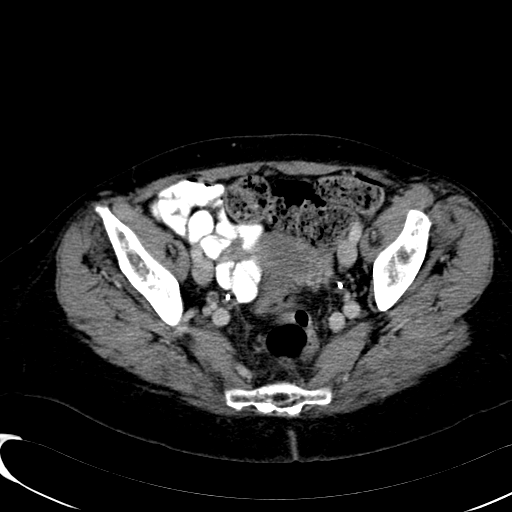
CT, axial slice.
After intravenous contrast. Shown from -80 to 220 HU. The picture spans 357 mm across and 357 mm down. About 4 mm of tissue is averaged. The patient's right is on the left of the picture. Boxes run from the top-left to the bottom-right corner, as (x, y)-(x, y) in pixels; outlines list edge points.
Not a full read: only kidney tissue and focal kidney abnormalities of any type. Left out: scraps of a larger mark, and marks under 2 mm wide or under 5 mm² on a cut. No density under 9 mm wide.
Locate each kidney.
The slice lies below the level of the kidneys, by about 12 cm; no kidney tissue is cut.
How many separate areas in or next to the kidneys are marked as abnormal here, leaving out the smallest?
None.